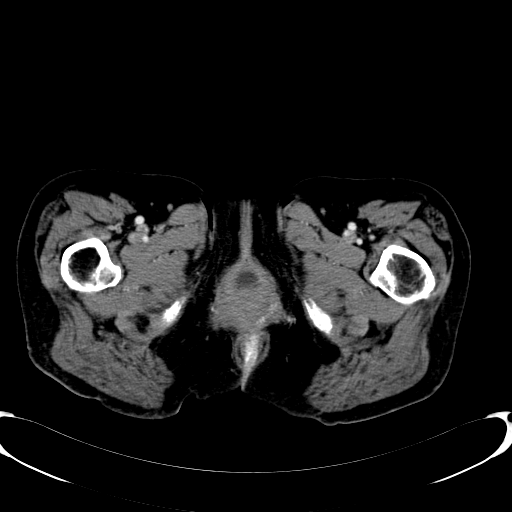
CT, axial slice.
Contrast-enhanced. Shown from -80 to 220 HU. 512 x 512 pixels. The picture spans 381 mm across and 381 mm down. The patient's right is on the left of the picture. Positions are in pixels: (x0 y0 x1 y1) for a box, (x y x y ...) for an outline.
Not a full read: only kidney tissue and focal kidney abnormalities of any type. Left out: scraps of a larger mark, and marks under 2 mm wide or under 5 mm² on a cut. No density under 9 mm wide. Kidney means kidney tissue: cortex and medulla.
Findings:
No kidney is on this slice, which lies about 20 cm below the level of the kidney.